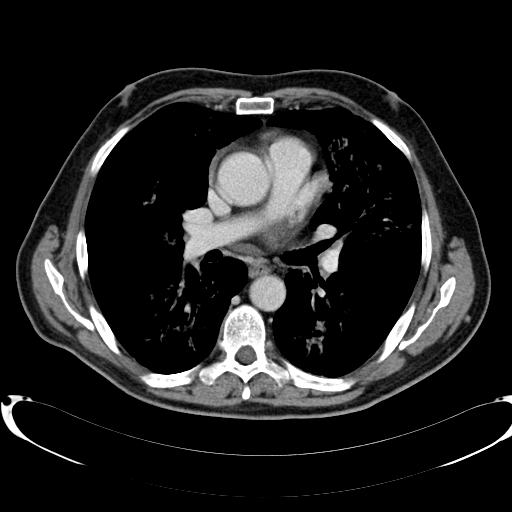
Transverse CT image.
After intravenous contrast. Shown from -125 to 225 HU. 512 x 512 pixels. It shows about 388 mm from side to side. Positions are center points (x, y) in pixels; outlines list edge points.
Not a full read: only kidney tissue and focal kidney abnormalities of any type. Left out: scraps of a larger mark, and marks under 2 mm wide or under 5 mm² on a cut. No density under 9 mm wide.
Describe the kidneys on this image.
This slice is about 17 cm above the level of the kidneys and shows no kidney.